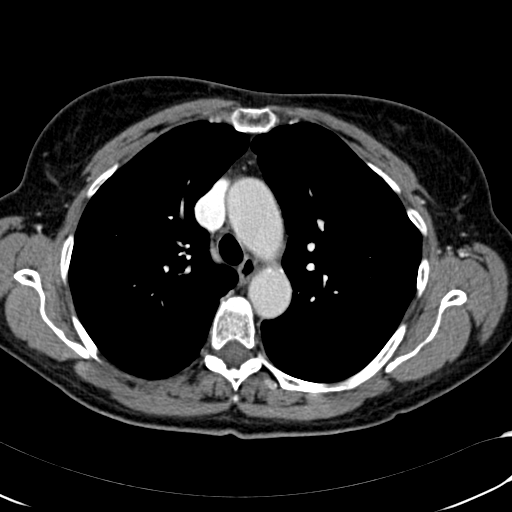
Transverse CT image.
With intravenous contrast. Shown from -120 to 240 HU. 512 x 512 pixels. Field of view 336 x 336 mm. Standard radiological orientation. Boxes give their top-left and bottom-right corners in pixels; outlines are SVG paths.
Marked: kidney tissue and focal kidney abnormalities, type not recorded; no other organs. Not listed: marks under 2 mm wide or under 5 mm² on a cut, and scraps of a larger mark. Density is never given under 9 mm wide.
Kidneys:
The slice lies above the level of the kidneys, by roughly 18 cm; no kidney tissue is cut.